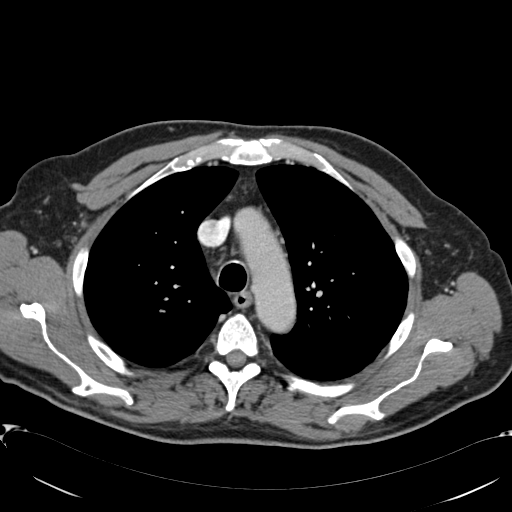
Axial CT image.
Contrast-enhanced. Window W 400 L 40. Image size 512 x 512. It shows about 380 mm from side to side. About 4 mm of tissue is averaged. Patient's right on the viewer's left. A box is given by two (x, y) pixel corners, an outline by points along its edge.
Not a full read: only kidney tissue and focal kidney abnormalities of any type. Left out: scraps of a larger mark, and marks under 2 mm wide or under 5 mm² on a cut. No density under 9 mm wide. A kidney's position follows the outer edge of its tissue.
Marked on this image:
This slice is roughly 22 cm above the level of the kidney and shows no kidney.